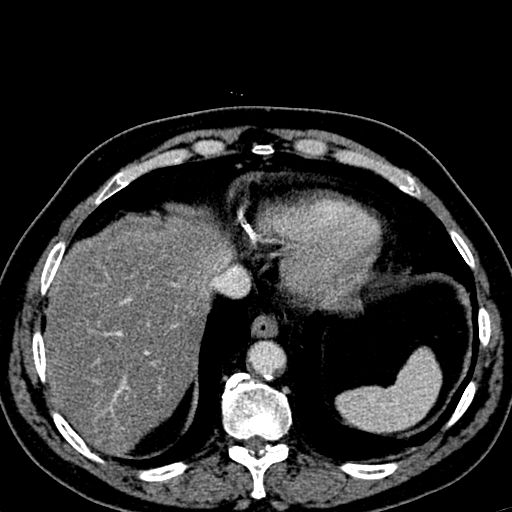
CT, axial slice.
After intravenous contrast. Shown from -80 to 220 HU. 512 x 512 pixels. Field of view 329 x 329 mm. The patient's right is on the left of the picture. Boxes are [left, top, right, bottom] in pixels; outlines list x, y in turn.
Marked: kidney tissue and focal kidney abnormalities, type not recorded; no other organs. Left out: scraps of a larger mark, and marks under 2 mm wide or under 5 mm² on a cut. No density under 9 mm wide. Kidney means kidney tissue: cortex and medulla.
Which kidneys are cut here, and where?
This slice is about 3 cm above the level of the kidneys and shows no kidney.
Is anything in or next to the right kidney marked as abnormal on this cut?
No.
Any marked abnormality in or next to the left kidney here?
No.